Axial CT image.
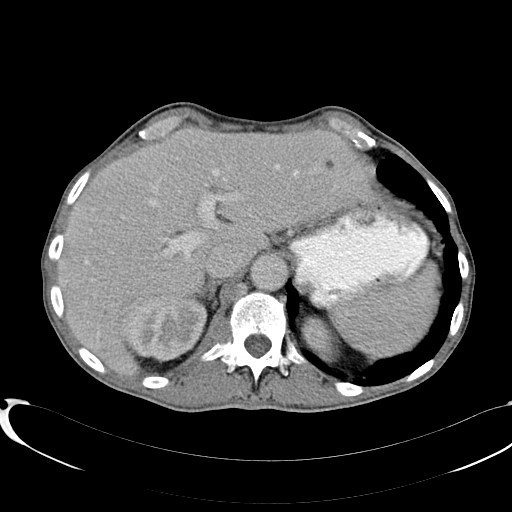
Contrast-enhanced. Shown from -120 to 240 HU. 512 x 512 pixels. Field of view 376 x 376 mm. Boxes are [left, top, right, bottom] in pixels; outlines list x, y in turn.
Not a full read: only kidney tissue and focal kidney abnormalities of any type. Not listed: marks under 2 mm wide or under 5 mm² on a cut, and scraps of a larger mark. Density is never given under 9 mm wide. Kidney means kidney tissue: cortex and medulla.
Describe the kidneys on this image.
The right renal parenchyma is at [123, 294, 209, 363]. Left kidney [303, 315, 340, 362]; the slice crosses its upper pole.
No lesion is recorded in either kidney on this cut.